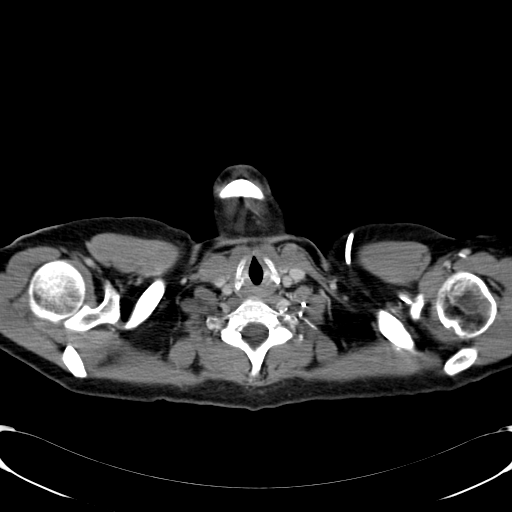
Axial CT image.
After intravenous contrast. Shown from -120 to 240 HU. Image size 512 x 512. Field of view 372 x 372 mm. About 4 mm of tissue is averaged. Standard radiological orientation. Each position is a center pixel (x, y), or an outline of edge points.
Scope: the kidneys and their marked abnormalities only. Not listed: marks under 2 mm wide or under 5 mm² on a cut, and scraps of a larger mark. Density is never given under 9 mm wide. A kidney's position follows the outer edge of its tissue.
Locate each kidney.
No kidney is on this slice, which lies roughly 24 cm above the level of the kidneys.
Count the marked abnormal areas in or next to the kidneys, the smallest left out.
None.